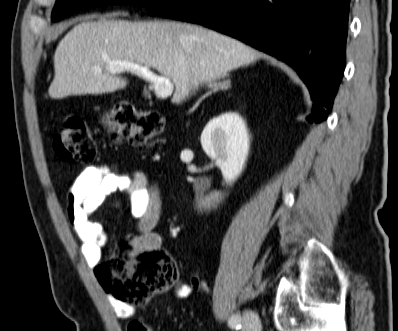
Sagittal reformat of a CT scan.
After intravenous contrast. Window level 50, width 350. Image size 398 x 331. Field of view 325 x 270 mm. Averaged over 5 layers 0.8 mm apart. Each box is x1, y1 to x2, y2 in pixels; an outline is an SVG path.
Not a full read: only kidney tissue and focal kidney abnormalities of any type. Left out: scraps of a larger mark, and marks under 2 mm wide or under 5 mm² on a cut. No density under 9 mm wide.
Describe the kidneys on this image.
Right kidney tissue: in two parts, outline M214 193H218L219 199L214 206H200L199 205L200 200L208 198Z and outline M227 112L237 113L242 117L249 135V149L247 158L241 173L233 181H227L223 177L220 168L206 154L201 145V135L206 125L212 118L218 117L221 114Z.
The right kidney shows no marked focal abnormality here.